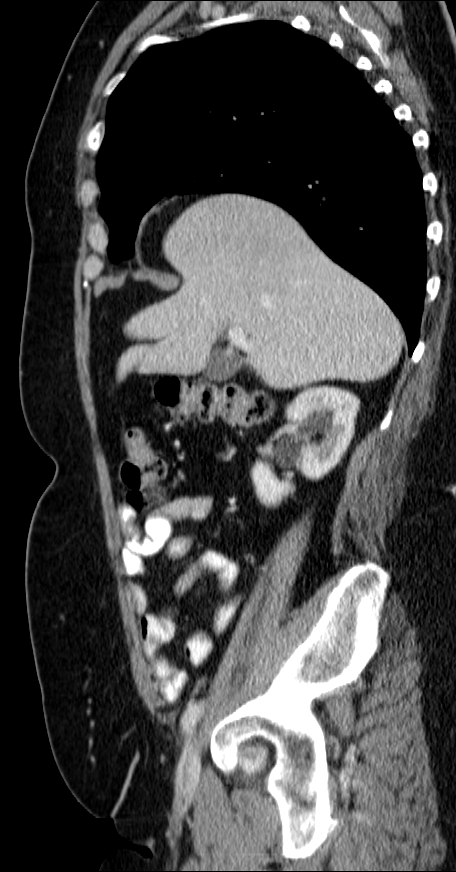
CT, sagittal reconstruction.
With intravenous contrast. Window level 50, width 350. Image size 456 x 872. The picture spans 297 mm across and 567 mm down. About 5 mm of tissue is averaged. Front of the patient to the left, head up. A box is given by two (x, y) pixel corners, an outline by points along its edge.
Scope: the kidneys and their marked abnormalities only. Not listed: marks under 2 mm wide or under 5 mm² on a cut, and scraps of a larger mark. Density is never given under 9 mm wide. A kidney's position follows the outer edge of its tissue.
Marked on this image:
Right kidney tissue: in two parts, outline (259, 461) (267, 461) (272, 471) (281, 480) (288, 480) (290, 483) (290, 490) (275, 505) (265, 505) (260, 501) (257, 494) (253, 480) (253, 469) (255, 464) and outline (321, 385) (334, 385) (342, 389) (348, 390) (358, 400) (359, 407) (355, 419) (352, 439) (345, 454) (340, 462) (326, 475) (315, 480) (308, 478) (302, 472) (302, 454) (304, 449) (308, 445) (316, 443) (323, 438) (330, 427) (331, 417) (328, 413) (317, 411) (313, 413) (302, 424) (292, 424) (287, 419) (286, 411) (287, 406) (303, 390).
No focal abnormality is marked in the right kidney on this image.